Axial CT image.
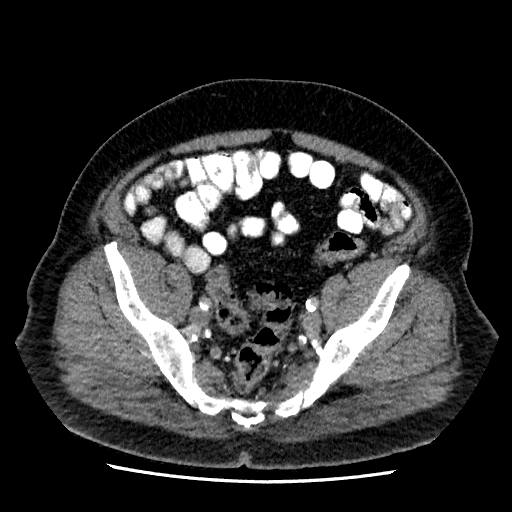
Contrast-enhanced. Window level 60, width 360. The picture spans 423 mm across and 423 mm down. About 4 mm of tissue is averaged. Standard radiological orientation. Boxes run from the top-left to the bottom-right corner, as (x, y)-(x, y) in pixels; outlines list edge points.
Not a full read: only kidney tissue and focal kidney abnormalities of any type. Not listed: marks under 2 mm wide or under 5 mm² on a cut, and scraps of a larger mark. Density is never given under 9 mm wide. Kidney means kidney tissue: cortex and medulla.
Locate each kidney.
The slice lies below the level of the kidneys, by roughly 8 cm; no kidney tissue is cut.
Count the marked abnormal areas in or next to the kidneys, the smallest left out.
None.